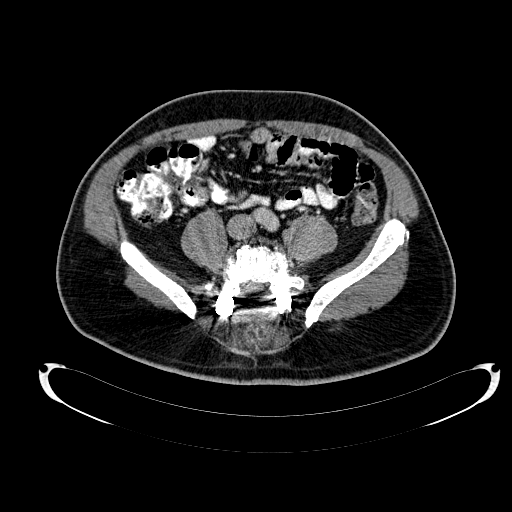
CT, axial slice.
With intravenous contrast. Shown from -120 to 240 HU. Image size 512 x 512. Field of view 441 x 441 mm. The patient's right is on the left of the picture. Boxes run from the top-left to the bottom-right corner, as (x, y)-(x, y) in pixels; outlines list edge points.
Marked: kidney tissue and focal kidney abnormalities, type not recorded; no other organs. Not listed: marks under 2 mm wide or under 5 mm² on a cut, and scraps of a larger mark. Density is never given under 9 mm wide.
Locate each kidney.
This slice is roughly 4 cm below the level of the kidneys and shows no kidney.
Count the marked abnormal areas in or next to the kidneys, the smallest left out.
None.